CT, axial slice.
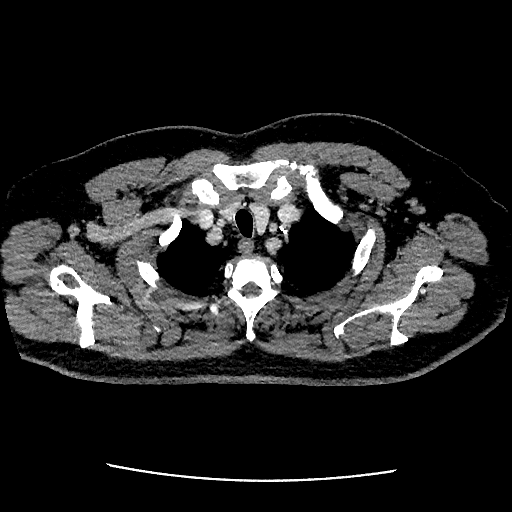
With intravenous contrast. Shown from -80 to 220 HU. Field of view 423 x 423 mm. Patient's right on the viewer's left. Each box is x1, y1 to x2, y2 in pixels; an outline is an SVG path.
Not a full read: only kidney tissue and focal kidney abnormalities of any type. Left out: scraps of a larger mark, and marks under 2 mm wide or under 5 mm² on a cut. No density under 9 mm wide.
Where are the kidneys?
This slice is about 25 cm above the level of the kidneys and shows no kidney.
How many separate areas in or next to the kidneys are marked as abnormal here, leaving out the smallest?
None.